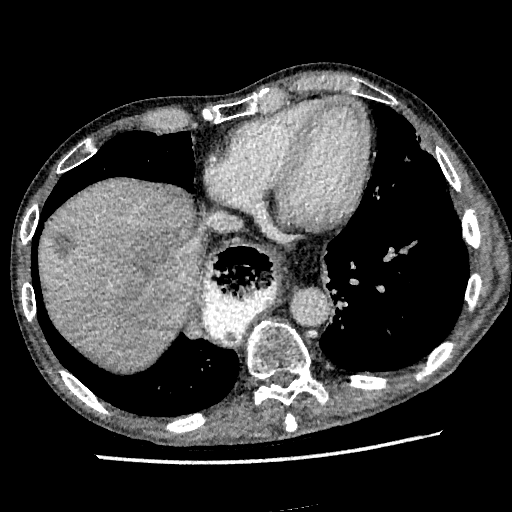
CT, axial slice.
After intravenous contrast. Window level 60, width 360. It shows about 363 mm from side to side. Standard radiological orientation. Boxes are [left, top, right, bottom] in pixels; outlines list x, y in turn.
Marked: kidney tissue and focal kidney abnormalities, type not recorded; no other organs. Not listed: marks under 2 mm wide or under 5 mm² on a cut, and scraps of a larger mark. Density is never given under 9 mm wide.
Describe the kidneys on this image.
No kidney is on this slice, which lies about 3 cm above the level of the kidneys.